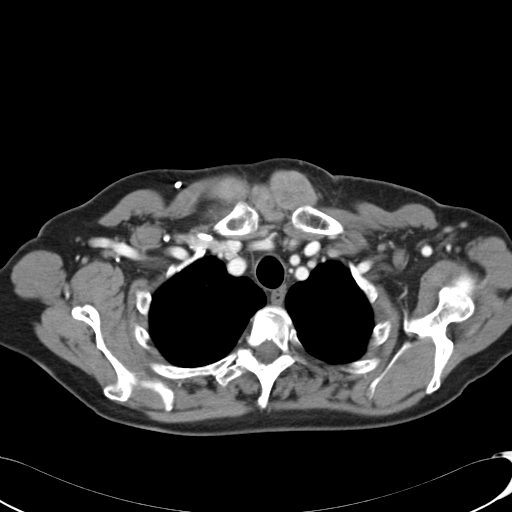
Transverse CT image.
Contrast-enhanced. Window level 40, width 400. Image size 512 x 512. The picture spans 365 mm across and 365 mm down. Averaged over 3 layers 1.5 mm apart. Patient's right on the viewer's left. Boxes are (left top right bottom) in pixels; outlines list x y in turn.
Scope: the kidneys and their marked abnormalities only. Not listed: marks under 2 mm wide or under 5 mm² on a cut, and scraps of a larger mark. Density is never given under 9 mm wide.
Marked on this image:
No kidney is on this slice, which lies about 21 cm above the level of the kidneys.